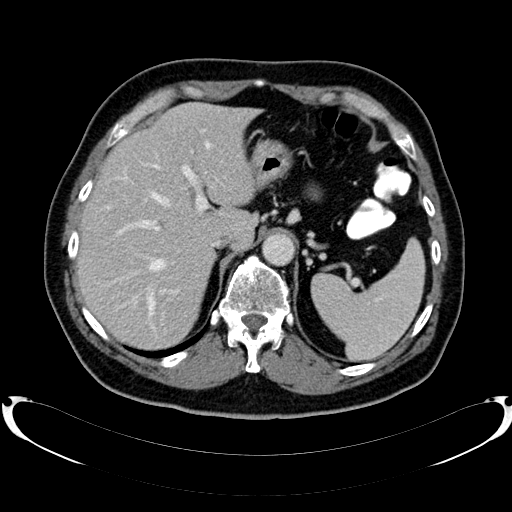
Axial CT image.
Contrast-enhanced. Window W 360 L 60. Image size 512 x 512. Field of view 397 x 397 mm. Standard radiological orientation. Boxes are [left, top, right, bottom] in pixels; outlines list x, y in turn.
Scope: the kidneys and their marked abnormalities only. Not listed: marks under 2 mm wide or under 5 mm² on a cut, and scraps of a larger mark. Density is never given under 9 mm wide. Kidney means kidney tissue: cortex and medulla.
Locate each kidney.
This slice is about 3 cm above the level of the kidneys and shows no kidney.
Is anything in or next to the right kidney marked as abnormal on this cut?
No.
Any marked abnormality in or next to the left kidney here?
No.